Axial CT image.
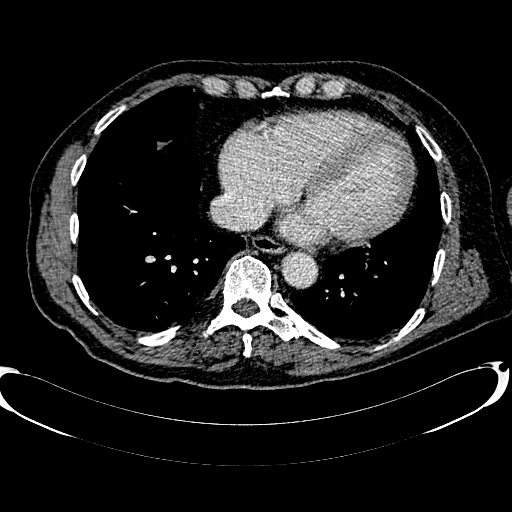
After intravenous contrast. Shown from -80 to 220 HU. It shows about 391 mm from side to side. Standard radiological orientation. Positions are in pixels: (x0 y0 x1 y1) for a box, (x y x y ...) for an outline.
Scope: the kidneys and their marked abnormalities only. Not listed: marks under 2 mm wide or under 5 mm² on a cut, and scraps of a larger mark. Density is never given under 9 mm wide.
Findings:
The slice lies above the level of the kidneys, by roughly 8 cm; no kidney tissue is cut.